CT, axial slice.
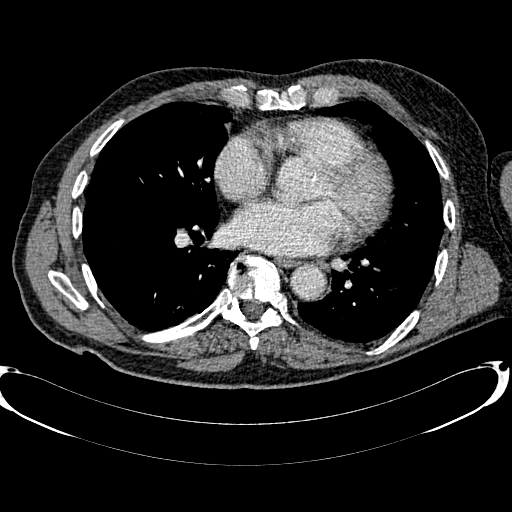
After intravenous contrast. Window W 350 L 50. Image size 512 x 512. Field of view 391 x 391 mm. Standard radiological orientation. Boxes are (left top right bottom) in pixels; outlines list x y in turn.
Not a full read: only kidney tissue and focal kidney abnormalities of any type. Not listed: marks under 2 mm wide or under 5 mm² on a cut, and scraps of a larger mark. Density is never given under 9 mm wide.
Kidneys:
The slice lies above the level of the kidneys, by about 12 cm; no kidney tissue is cut.